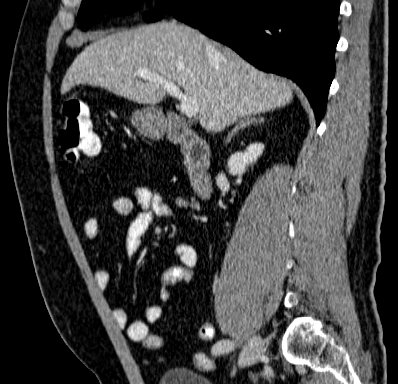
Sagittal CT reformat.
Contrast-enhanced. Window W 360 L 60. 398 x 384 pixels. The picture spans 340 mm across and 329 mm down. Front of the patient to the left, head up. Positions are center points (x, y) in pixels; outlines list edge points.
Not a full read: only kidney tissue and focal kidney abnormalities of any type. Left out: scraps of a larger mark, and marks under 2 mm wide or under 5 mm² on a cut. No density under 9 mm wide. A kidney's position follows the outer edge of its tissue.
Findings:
Right kidney tissue: outline (251, 144) (265, 144) (265, 149) (260, 152) (257, 160) (250, 165) (250, 168) (244, 174) (234, 174) (232, 173) (233, 171) (229, 170) (227, 168) (227, 165) (230, 162) (230, 158) (233, 156) (233, 153) (238, 151) (243, 151) (245, 149) (244, 146) (248, 146).
No focal lesion is recorded in the right kidney on this cut.